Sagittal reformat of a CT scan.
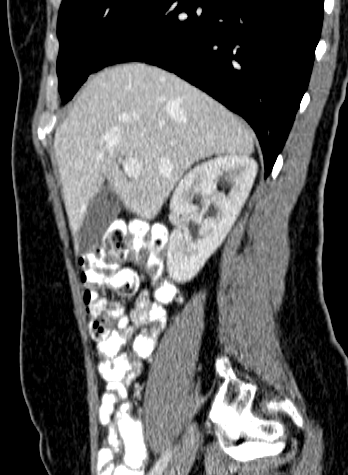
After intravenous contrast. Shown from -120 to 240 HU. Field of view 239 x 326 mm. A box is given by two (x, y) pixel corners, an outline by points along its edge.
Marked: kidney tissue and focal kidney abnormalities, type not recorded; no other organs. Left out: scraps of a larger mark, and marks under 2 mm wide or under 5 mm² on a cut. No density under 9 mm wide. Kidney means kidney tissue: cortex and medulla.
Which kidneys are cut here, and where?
Right kidney (165, 153)-(259, 284).
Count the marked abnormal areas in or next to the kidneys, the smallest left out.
None.
The right kidney shows no marked lesion here.